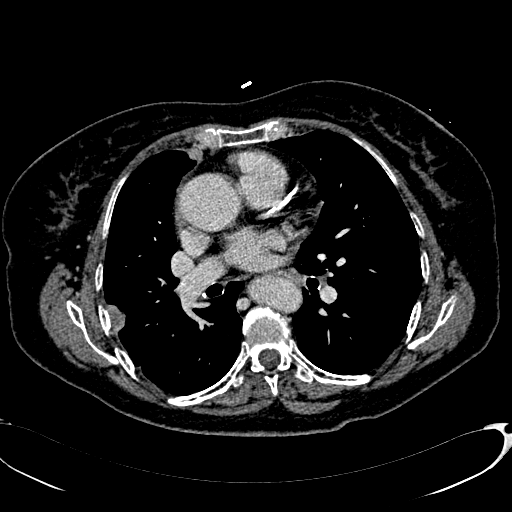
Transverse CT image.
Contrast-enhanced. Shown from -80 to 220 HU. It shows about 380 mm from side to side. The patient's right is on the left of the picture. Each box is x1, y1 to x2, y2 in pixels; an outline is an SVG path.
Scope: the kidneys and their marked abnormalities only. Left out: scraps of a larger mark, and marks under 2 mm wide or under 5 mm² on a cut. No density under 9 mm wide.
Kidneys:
This slice is about 14 cm above the level of the kidneys and shows no kidney.